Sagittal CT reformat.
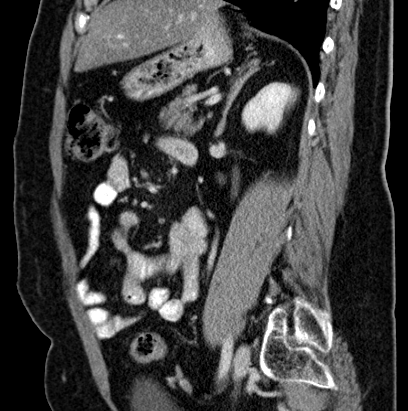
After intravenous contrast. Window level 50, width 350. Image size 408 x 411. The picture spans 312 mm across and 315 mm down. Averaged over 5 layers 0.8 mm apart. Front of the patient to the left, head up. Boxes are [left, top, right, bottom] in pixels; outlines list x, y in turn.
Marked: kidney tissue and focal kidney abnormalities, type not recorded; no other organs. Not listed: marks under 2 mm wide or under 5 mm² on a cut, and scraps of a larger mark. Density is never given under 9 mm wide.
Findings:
Left kidney tissue: outline [271, 83, 284, 83, 295, 89, 295, 96, 291, 105, 285, 111, 280, 125, 273, 132, 266, 128, 248, 128, 243, 120, 244, 110, 247, 104].
No focal lesion is recorded in the left kidney on this cut.